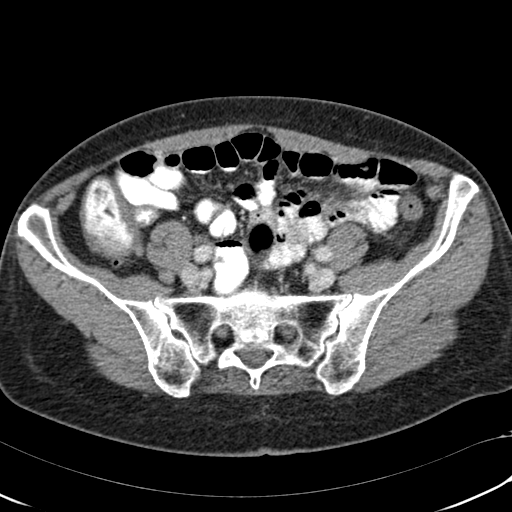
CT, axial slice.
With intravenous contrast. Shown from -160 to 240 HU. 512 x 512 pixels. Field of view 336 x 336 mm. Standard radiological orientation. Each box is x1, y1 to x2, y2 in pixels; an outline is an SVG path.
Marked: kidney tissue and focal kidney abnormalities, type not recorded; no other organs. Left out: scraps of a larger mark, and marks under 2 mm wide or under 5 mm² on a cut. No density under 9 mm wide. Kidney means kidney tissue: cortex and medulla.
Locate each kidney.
No kidney is on this slice, which lies roughly 7 cm below the level of the kidneys.
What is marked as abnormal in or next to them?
None.